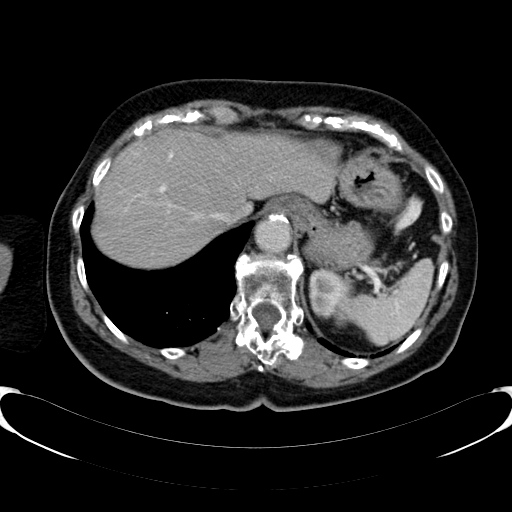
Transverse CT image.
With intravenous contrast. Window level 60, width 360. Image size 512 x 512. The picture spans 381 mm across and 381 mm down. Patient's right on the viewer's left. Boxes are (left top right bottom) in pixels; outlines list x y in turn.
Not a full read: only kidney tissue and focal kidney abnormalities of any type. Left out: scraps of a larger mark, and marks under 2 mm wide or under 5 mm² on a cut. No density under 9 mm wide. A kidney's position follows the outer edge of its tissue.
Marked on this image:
The right kidney is not seen on this cut. The left renal parenchyma is at (308 270 352 325), at the level of its upper pole.